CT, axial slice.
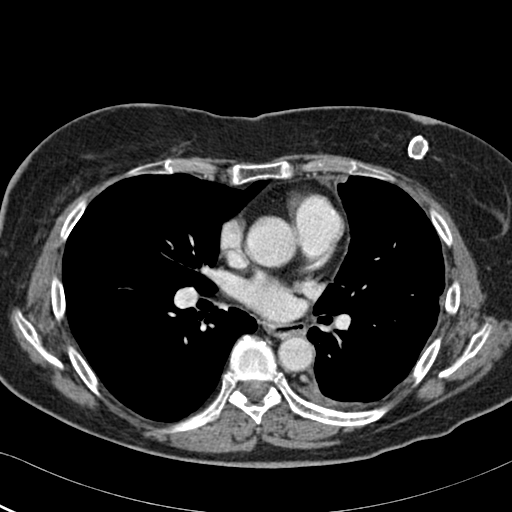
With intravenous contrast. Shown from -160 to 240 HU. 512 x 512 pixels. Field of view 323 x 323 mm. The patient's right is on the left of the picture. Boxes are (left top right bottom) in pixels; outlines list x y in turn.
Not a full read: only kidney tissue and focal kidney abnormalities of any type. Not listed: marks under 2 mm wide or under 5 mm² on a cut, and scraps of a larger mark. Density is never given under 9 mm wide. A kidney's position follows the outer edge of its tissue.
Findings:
The slice lies above the level of the kidneys, by about 13 cm; no kidney tissue is cut.